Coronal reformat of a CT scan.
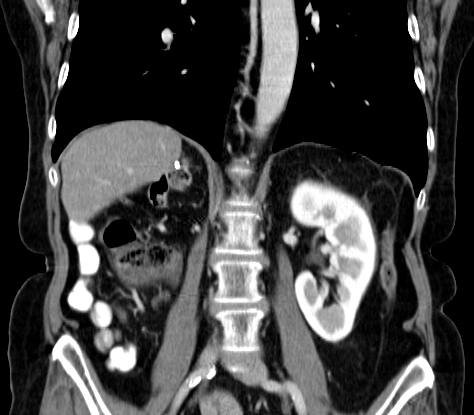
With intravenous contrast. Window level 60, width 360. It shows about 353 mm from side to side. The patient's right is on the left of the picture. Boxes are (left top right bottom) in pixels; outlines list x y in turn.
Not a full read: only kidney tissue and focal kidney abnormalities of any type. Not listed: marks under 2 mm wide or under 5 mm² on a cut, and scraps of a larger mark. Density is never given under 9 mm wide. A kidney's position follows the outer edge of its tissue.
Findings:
No right kidney on this image. Left kidney tissue: outline (305 181 311 181 314 183 331 187 353 198 367 214 375 238 376 253 374 271 370 282 360 301 351 331 344 339 338 343 329 343 313 330 301 310 295 290 295 284 298 276 304 271 308 271 316 279 319 286 327 295 324 303 324 305 327 307 330 306 335 301 336 289 339 282 338 278 333 273 332 270 332 255 336 251 336 249 328 241 325 231 318 227 301 225 293 217 291 210 291 200 294 190 297 186).
The left kidney shows no marked focal lesion here.